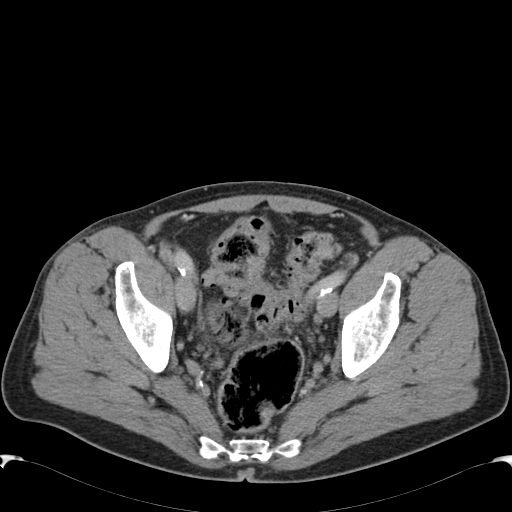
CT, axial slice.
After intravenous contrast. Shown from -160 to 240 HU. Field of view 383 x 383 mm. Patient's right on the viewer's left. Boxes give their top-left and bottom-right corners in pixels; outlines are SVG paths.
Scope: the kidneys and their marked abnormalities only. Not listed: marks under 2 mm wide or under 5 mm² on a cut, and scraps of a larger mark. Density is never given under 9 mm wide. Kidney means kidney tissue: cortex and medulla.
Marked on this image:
The slice lies below the level of the kidneys, by roughly 13 cm; no kidney tissue is cut.